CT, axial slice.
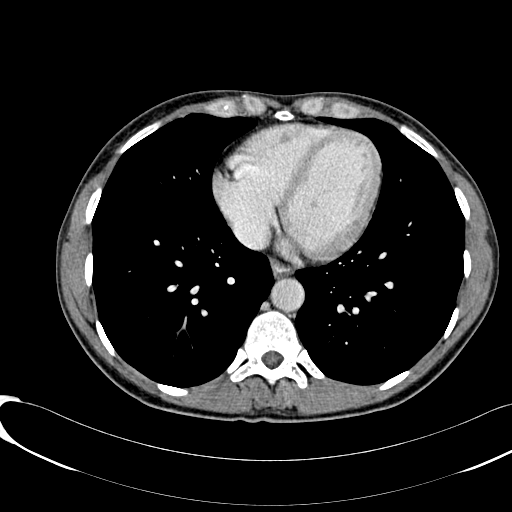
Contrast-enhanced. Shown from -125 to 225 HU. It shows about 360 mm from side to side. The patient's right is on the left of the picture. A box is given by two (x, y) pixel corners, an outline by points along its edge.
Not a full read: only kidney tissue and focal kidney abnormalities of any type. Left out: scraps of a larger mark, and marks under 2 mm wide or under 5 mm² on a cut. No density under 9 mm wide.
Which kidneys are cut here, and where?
This slice is roughly 5 cm above the level of the kidneys and shows no kidney.
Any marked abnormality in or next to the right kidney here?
No.
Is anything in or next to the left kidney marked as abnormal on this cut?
No.